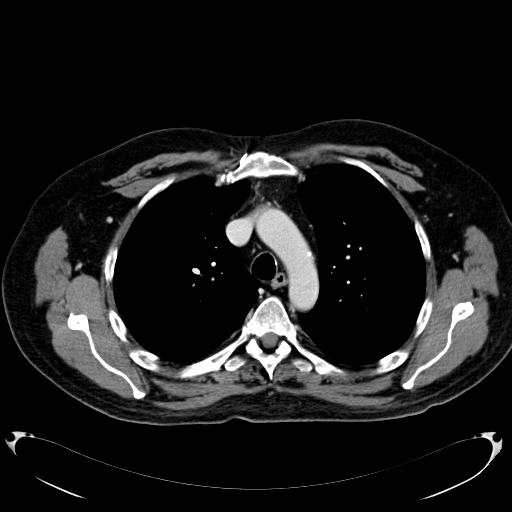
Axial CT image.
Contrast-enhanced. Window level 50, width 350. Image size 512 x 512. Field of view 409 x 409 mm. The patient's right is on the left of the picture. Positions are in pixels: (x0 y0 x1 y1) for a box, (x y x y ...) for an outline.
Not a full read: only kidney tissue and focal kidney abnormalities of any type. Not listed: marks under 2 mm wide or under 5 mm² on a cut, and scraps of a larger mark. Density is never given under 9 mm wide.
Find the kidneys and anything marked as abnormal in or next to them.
No kidney is on this slice, which lies roughly 17 cm above the level of the kidneys.